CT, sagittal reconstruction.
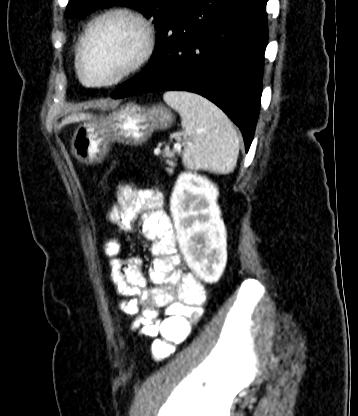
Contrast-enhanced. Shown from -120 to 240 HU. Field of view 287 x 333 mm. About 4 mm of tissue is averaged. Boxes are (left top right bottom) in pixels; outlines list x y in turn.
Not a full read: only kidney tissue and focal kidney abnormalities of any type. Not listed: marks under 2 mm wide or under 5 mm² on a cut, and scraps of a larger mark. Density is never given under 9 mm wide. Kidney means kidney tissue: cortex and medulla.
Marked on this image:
Left kidney (168 170 229 285).
No focal abnormality is marked in the left kidney on this image.